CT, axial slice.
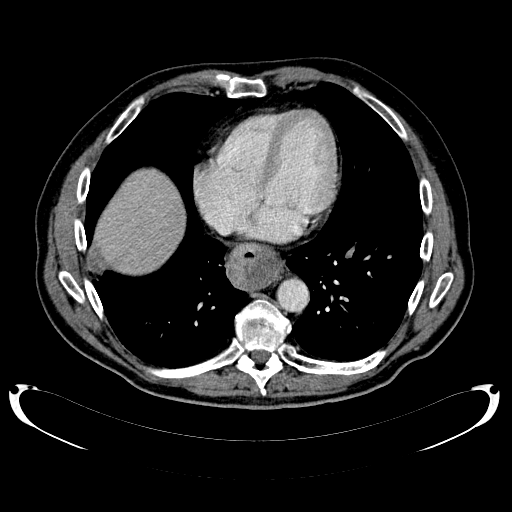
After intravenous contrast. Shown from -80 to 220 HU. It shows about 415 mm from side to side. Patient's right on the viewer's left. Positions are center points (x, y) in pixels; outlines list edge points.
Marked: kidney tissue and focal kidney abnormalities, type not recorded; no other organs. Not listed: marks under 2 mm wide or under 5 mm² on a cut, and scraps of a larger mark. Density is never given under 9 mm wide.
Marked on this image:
The slice lies above the level of the kidneys, by about 9 cm; no kidney tissue is cut.